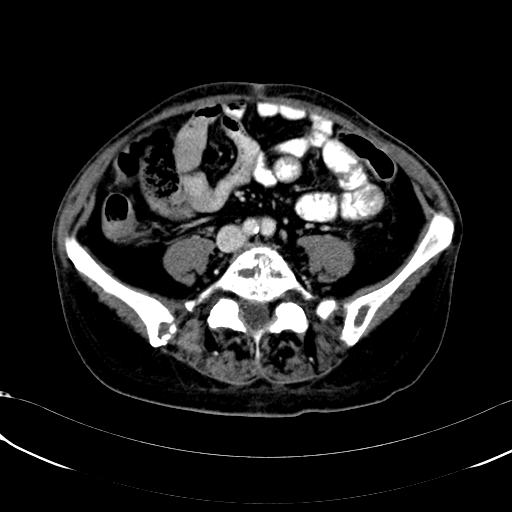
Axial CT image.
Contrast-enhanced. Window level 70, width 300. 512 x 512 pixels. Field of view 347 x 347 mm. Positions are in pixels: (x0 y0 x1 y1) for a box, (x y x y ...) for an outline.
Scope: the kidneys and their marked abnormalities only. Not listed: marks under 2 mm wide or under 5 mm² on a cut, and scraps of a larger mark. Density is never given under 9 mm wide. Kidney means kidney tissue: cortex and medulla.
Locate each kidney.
No kidney is on this slice, which lies less than 3 cm below the level of the kidneys.
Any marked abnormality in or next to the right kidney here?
No.
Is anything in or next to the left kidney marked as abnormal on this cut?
No.